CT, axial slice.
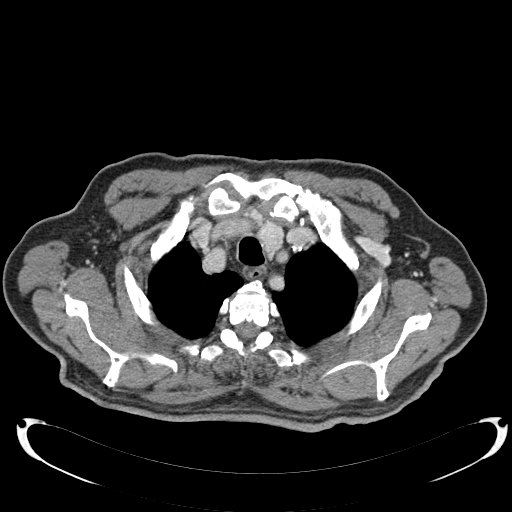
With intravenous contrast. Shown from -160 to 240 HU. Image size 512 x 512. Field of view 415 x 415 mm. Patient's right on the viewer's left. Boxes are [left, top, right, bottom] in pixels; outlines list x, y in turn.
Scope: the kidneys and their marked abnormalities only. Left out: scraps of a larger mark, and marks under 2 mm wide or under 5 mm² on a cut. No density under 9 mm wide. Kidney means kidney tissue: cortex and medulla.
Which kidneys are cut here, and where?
This slice is roughly 28 cm above the level of the kidneys and shows no kidney.
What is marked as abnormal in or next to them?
None.